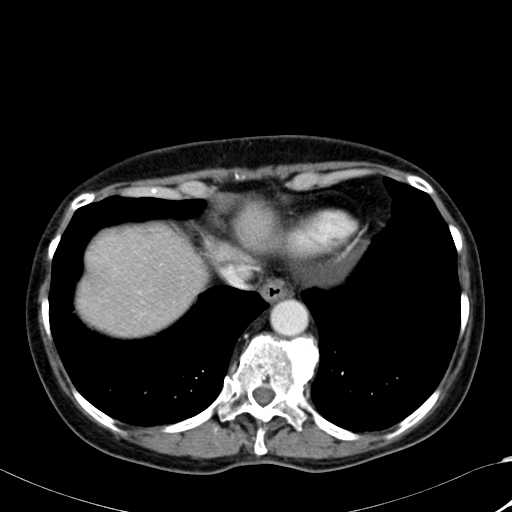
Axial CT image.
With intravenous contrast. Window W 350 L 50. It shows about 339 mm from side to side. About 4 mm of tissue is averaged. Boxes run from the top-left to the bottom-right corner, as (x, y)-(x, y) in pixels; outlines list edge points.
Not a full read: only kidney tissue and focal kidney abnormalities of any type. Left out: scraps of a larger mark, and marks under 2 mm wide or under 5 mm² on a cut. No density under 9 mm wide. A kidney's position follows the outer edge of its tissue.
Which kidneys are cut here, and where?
This slice is roughly 4 cm above the level of the kidney and shows no kidney.
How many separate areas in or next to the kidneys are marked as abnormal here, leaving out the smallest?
None.